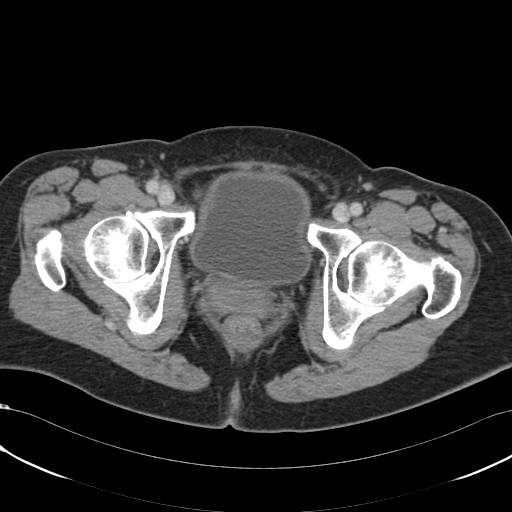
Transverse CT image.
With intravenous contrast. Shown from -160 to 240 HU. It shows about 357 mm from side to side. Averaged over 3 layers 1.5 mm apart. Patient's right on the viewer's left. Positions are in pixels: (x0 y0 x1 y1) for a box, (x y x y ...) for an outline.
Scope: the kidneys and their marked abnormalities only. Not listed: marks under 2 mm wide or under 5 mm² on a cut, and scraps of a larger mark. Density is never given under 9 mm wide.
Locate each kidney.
The slice lies below the level of the kidneys, by about 14 cm; no kidney tissue is cut.
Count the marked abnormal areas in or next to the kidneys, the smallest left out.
None.